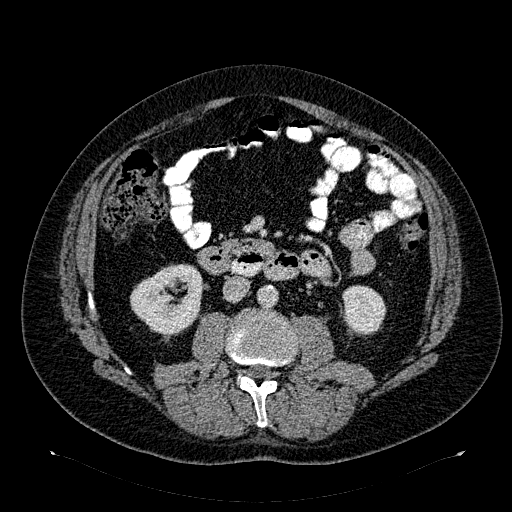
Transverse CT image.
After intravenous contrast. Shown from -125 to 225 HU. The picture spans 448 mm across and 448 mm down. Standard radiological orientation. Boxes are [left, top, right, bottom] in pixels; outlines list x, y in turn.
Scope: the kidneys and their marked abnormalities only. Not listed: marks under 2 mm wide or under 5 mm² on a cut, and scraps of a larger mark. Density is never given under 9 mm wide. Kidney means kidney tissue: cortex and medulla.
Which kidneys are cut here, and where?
The right renal parenchyma is at [128, 263, 204, 335]. The left renal parenchyma is at [342, 284, 387, 335], cut through its lower pole.
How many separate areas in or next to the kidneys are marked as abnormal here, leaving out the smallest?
None.
No focal lesion is recorded in either kidney on this cut.